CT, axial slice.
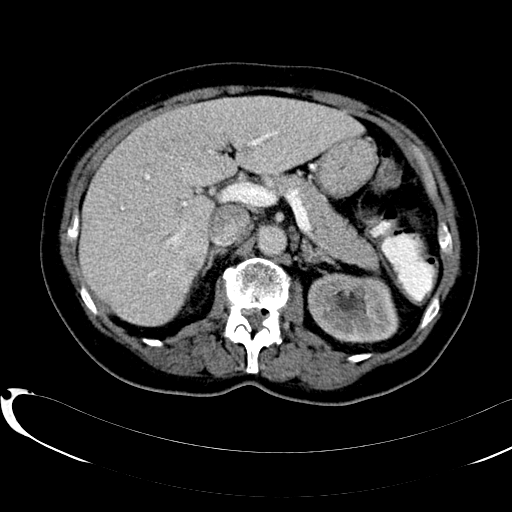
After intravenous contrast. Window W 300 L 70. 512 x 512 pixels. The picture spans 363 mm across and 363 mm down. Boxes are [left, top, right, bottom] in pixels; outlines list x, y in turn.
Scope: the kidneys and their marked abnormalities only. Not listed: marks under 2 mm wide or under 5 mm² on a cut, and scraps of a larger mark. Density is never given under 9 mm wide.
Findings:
No right kidney on this image. Left kidney tissue: [305, 272, 400, 345], cut through its upper third.
The left kidney shows no marked abnormality here.